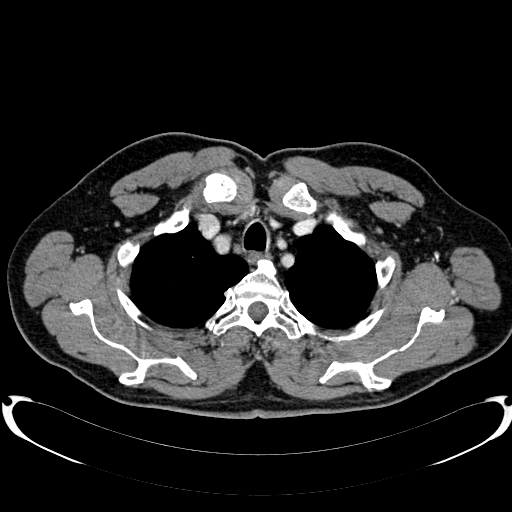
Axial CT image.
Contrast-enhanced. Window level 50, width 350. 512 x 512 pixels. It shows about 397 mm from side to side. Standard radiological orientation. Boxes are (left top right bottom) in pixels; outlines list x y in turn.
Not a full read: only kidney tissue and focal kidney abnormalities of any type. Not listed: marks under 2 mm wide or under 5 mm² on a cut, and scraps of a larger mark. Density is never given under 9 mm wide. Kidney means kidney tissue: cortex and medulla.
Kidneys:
The slice lies above the level of the kidneys, by about 24 cm; no kidney tissue is cut.